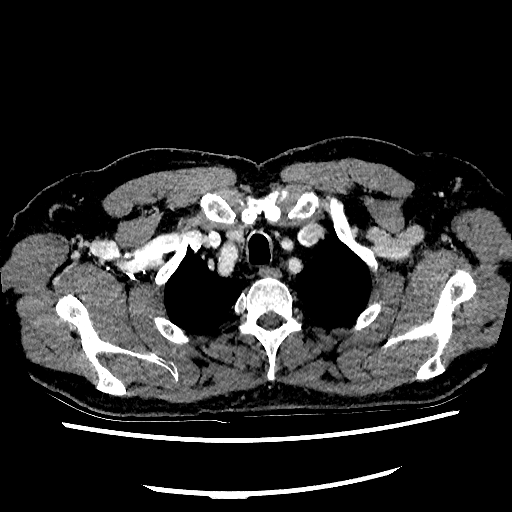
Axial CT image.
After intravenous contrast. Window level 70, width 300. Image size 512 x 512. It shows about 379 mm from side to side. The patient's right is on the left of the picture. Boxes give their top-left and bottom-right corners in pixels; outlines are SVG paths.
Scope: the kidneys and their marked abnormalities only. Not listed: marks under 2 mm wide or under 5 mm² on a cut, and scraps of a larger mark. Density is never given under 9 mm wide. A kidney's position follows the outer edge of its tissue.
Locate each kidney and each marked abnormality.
No kidney is on this slice, which lies roughly 26 cm above the level of the kidneys.